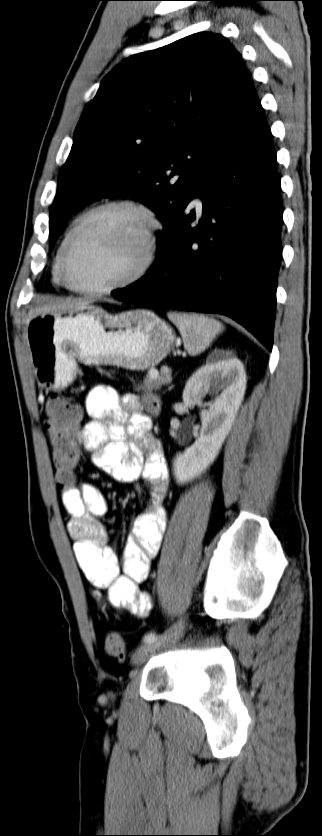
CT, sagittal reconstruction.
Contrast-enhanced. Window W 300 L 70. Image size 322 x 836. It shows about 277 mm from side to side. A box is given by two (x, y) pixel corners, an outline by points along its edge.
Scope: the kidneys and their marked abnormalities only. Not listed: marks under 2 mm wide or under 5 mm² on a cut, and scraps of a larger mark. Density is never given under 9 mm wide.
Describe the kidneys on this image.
Left kidney tissue: outline (227, 350) (231, 350) (241, 360) (247, 376) (246, 388) (241, 407) (236, 416) (231, 431) (228, 434) (224, 444) (213, 462) (205, 471) (194, 479) (188, 482) (179, 483) (177, 482) (174, 475) (175, 458) (179, 453) (181, 453) (195, 442) (201, 426) (200, 411) (211, 403) (220, 392) (219, 390) (210, 392) (204, 397) (203, 402) (199, 406) (188, 407) (183, 402) (183, 392) (186, 382) (191, 375) (205, 362) (211, 364) (214, 362) (225, 360) (228, 356) (226, 351).
The left kidney has a focal abnormality of 19 x 12 mm, upper pole, at (206, 349)-(229, 365); about 30 HU inside, hypodense to the adjacent parenchyma (115 HU).